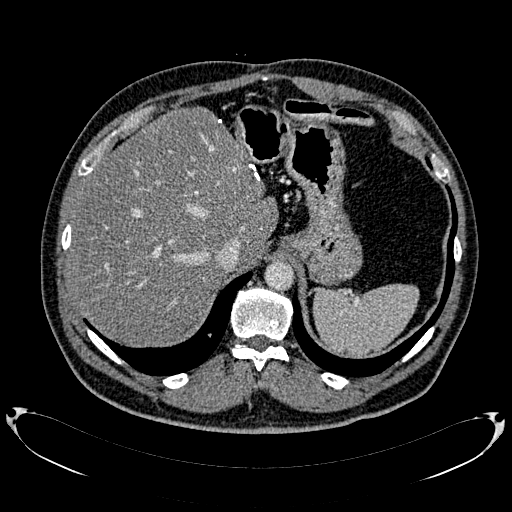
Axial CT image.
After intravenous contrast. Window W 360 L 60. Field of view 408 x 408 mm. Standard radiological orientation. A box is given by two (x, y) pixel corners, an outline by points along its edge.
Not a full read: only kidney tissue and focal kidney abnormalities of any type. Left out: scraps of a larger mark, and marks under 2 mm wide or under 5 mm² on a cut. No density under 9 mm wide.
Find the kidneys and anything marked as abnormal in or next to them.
The slice lies above the level of the kidneys, by about 6 cm; no kidney tissue is cut.